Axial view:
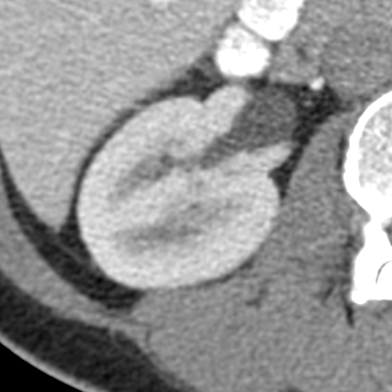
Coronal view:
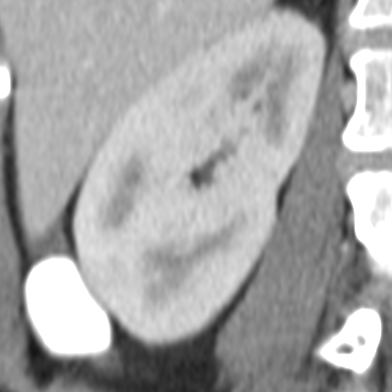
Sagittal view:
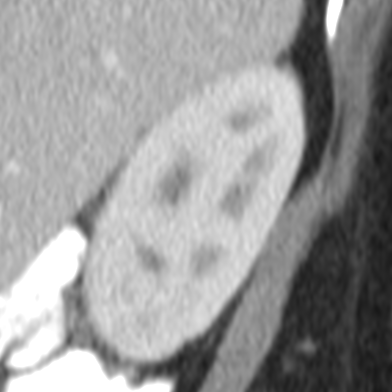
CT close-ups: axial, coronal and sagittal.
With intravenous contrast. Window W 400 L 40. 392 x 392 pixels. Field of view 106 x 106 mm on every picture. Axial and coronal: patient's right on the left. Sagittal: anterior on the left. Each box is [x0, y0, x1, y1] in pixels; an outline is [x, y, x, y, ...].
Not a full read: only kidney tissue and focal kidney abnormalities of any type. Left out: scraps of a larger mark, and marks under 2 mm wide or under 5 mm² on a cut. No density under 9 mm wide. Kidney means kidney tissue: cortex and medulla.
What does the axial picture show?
The right renal parenchyma is at [76, 94, 279, 290], at the level of its middle third.
No focal abnormality is marked in the right kidney on this image.
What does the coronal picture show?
Right kidney tissue: [70, 8, 329, 345].
No focal lesion is recorded in the right kidney on this cut.
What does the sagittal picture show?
Right kidney tissue: [83, 64, 307, 364].
No focal abnormality is marked in the right kidney on this image.